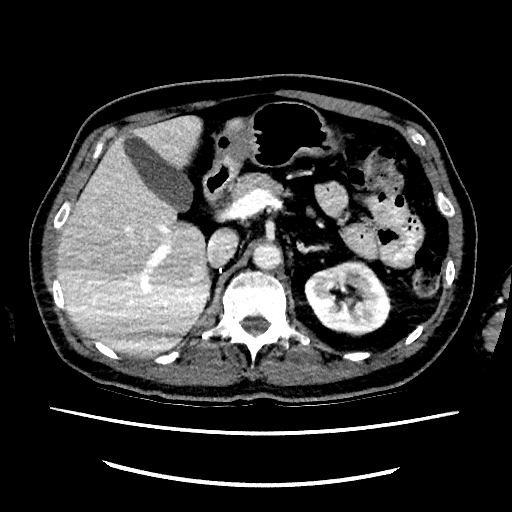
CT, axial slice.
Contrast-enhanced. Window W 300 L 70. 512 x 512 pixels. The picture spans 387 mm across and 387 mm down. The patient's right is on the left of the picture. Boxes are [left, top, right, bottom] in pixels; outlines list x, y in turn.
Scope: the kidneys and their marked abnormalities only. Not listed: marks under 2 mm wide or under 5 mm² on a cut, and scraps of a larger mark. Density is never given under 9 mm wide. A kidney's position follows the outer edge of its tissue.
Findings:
There is no right kidney. Left kidney tissue: [303, 260, 391, 337].